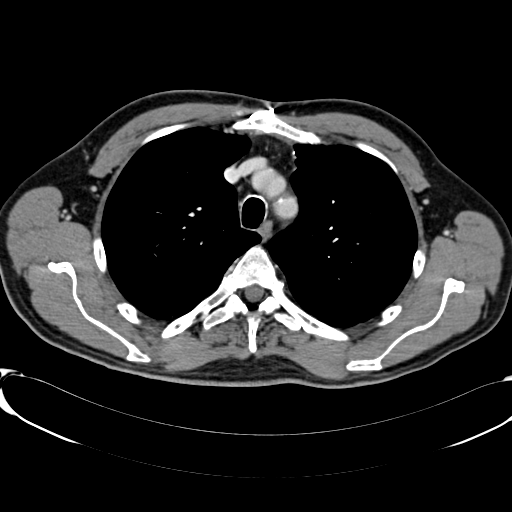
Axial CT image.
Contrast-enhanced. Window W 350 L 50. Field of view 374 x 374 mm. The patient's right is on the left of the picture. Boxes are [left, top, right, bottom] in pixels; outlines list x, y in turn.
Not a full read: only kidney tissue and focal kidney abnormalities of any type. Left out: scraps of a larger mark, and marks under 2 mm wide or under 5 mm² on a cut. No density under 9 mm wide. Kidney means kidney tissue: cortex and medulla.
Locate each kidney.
The slice lies above the level of the kidneys, by about 20 cm; no kidney tissue is cut.
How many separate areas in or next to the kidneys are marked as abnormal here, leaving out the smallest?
None.